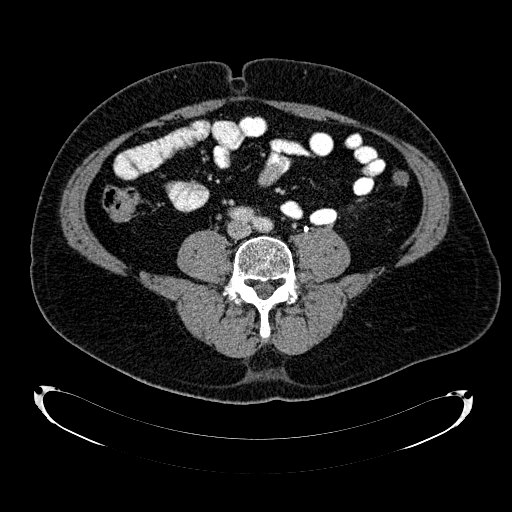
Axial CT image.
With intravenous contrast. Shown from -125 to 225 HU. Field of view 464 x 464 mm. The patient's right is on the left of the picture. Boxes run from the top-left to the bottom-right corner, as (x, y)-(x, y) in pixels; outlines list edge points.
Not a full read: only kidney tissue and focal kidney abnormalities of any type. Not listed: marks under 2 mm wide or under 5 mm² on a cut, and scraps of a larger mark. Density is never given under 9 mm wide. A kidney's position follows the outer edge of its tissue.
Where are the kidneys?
This slice is roughly 3 cm below the level of the kidneys and shows no kidney.
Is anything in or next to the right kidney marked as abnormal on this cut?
No.
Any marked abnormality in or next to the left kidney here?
No.